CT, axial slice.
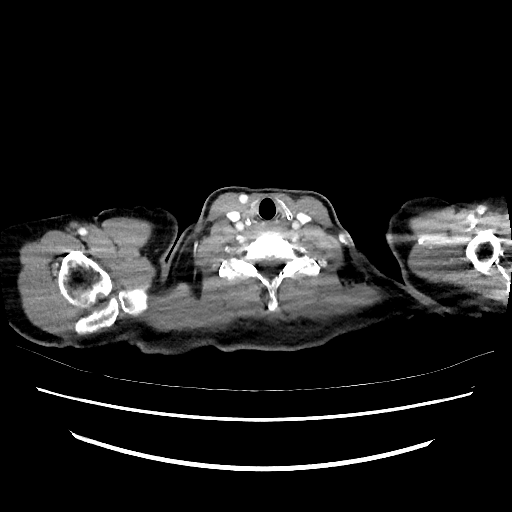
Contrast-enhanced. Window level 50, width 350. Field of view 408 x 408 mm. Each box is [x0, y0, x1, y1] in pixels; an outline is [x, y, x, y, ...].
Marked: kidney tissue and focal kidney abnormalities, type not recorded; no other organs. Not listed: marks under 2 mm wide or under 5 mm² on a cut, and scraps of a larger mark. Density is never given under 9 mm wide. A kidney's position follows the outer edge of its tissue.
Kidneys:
No kidney is on this slice, which lies roughly 28 cm above the level of the kidneys.